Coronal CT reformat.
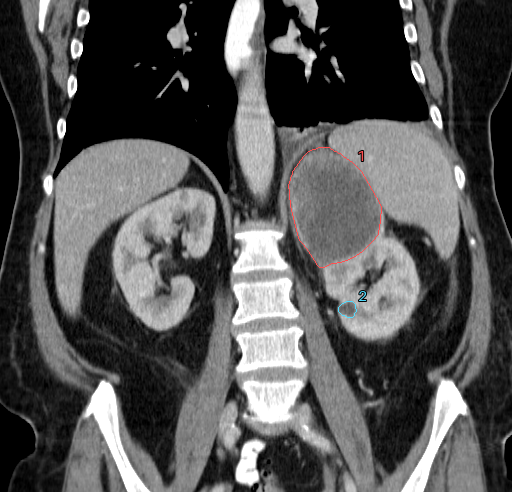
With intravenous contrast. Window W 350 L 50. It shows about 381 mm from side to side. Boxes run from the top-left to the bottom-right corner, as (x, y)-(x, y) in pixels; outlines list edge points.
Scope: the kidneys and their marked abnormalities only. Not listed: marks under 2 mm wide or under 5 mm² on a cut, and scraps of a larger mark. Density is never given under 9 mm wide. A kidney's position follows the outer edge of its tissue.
Right kidney tissue: (111, 187)-(217, 333). Left kidney tissue: outline (374, 237) (384, 237) (395, 240) (399, 242) (407, 250) (413, 259) (417, 271) (419, 280) (419, 294) (417, 306) (409, 321) (395, 335) (390, 339) (363, 340) (351, 334) (341, 324) (340, 313) (348, 316) (352, 316) (355, 311) (354, 306) (352, 303) (347, 303) (340, 306) (337, 300) (329, 296) (325, 289) (325, 281) (322, 273) (324, 266) (336, 261) (344, 260) (358, 253).
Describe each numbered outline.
1. 87 by 68 mm mass next to the left kidney, more likely arising from the adrenal gland than from the kidney; average density 30 HU, darker than the nearby kidney tissue (about 100 HU).
2. Focal lesion of the left kidney, medial part, 11 by 10 mm, mean about 15 HU, near water density.
Marked but not outlined on the picture:
The right kidney has a focal lesion of 6 by 5 mm, upper third, at (180, 189)-(189, 199).